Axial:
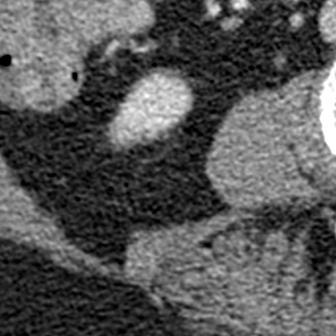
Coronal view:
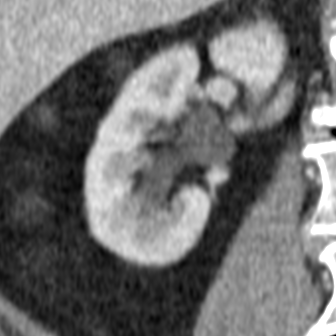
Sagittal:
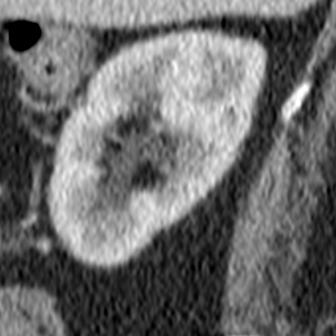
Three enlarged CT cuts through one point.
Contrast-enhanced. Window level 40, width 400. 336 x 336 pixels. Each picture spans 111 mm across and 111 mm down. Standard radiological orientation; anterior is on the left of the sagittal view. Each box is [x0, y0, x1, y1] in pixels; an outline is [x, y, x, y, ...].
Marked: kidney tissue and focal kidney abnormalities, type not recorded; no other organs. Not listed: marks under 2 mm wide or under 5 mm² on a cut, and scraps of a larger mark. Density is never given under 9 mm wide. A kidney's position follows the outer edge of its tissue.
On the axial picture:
Right kidney [104, 64, 197, 151]; the slice crosses its lower third.
The right kidney shows no marked focal lesion here.
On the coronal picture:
Right kidney tissue: in two parts, outline [174, 47, 190, 47, 194, 50, 198, 62, 197, 82, 176, 116, 172, 120, 161, 122, 150, 132, 142, 149, 143, 159, 135, 175, 134, 190, 149, 204, 166, 206, 187, 186, 199, 184, 209, 194, 209, 213, 194, 245, 173, 265, 161, 267, 131, 266, 104, 247, 96, 238, 90, 227, 85, 206, 86, 163, 94, 145, 98, 130, 128, 79, 144, 65, 150, 57] and outline [257, 21, 269, 22, 277, 31, 283, 48, 283, 60, 275, 82, 269, 91, 262, 96, 254, 96, 244, 85, 230, 79, 216, 64, 214, 56, 216, 41, 227, 30, 251, 25].
No focal lesion is recorded in the right kidney on this cut.
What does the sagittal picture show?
The right renal parenchyma is at [46, 28, 269, 274].
The right kidney shows no marked focal lesion here.